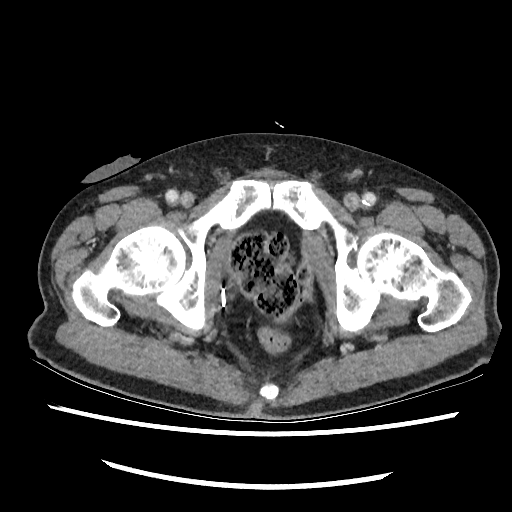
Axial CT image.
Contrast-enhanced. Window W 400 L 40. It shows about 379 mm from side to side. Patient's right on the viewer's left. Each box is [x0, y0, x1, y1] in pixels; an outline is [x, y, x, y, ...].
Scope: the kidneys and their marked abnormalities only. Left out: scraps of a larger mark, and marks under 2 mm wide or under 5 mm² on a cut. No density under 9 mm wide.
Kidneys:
This slice is roughly 19 cm below the level of the kidneys and shows no kidney.